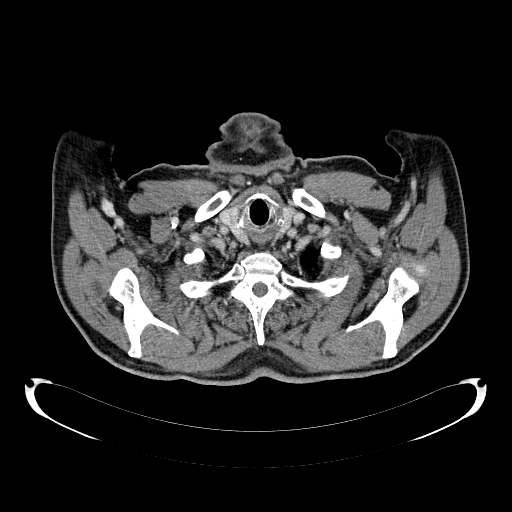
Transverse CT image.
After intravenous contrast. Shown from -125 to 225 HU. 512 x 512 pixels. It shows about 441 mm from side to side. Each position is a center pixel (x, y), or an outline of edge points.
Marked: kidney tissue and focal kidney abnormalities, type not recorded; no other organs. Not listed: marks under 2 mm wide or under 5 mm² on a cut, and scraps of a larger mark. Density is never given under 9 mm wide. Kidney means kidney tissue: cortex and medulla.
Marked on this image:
This slice is about 27 cm above the level of the kidneys and shows no kidney.